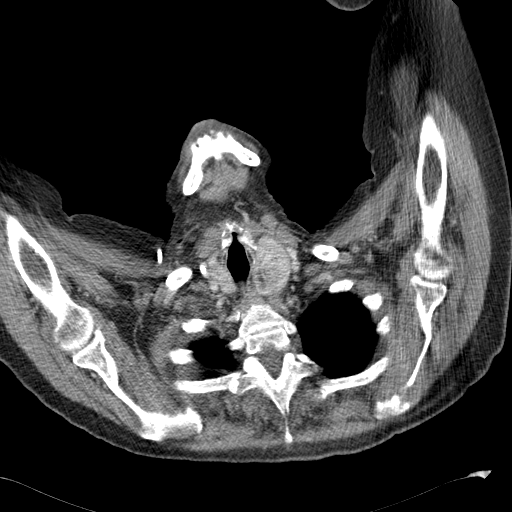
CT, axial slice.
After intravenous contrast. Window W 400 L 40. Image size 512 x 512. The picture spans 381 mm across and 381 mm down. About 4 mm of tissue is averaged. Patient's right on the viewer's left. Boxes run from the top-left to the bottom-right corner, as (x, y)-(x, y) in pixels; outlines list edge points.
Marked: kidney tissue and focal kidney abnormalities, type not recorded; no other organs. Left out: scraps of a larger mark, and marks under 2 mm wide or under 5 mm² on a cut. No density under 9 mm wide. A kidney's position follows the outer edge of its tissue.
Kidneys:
No kidney is on this slice, which lies about 20 cm above the level of the kidneys.